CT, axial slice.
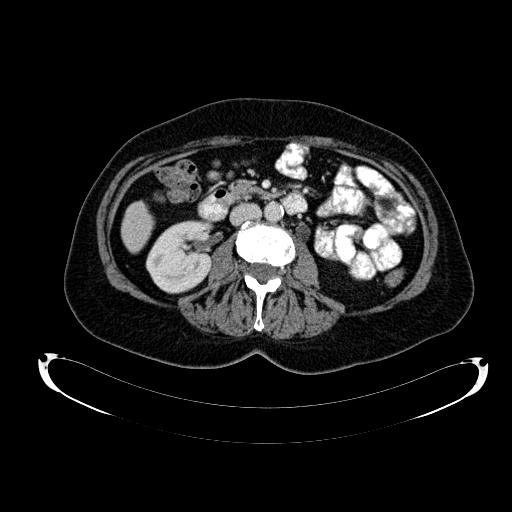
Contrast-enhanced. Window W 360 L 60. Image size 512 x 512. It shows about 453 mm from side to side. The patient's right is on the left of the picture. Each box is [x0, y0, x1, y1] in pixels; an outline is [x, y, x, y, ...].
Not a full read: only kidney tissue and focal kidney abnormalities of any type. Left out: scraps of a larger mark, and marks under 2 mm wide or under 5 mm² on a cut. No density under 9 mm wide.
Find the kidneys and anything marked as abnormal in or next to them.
Right kidney [144, 220, 214, 295], cut through its interpolar region. No left kidney on this image.
No focal abnormality is marked in the right kidney on this image.